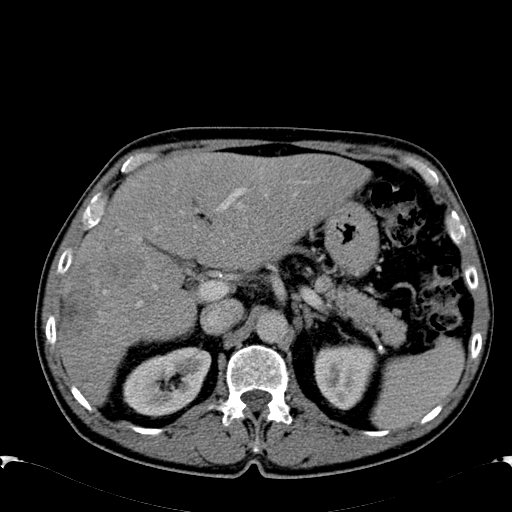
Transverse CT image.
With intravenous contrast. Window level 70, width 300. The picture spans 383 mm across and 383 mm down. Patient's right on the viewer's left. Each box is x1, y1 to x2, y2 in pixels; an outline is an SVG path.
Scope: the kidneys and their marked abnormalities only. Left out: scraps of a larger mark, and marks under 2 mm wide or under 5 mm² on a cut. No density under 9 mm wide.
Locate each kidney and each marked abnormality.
Right kidney tissue: outline M183 348H196L206 351L211 356V365L204 379L202 388L196 398L188 405L164 416L145 415L131 408L128 405L124 396L125 384L130 373L141 363L154 356L165 355L172 351Z. Left kidney tissue: outline M325 347H361L371 351L376 357L372 376L363 395L356 405L347 410L337 407L329 401L319 388L318 383L316 381L315 362L317 360L318 354Z, cut through its upper pole.
No focal abnormality is marked in either kidney on this image.